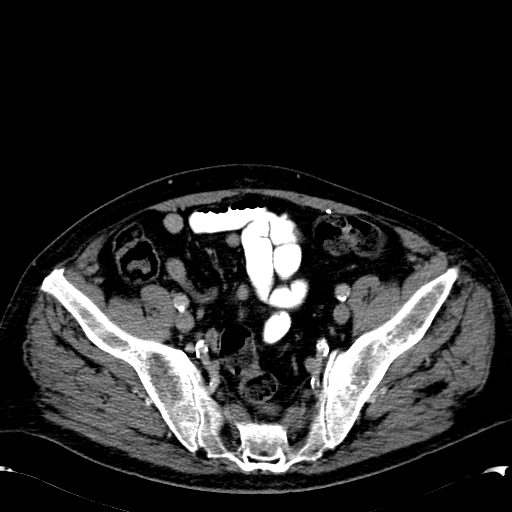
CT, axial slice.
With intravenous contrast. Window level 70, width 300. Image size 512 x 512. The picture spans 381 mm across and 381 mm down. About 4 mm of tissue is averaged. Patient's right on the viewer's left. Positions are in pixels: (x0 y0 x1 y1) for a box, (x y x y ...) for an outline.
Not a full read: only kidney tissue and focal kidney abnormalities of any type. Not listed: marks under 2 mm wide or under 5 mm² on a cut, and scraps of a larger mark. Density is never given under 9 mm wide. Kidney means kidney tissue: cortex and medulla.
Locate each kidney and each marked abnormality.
No kidney is on this slice, which lies about 12 cm below the level of the kidneys.